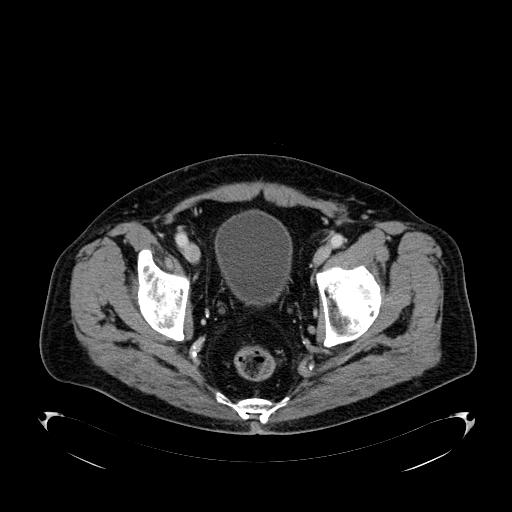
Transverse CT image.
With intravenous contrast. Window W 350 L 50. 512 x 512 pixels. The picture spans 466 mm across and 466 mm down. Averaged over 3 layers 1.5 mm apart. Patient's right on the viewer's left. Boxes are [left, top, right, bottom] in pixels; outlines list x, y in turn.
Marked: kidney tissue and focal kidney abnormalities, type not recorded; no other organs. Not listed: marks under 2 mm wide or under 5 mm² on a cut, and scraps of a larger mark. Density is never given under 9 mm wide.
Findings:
This slice is about 18 cm below the level of the kidneys and shows no kidney.